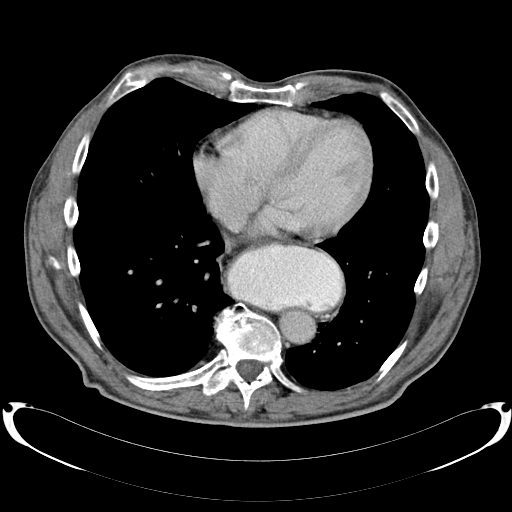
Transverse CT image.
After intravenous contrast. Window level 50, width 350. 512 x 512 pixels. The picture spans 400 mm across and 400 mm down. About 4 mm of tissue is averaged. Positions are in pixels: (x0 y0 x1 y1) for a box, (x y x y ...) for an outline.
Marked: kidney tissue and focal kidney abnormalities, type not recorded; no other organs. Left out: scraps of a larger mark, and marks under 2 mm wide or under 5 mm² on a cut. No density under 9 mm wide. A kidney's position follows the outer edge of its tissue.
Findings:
The slice lies above the level of the kidneys, by about 4 cm; no kidney tissue is cut.